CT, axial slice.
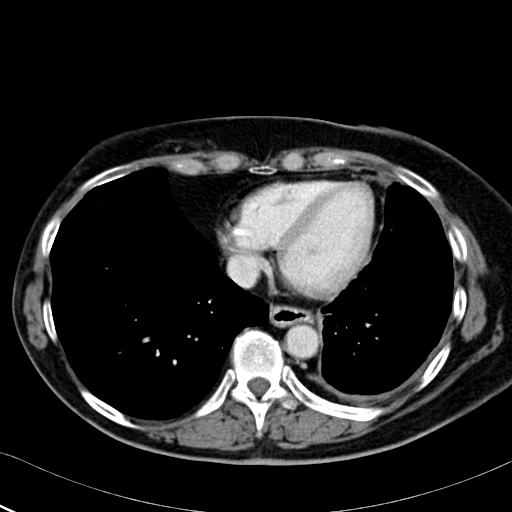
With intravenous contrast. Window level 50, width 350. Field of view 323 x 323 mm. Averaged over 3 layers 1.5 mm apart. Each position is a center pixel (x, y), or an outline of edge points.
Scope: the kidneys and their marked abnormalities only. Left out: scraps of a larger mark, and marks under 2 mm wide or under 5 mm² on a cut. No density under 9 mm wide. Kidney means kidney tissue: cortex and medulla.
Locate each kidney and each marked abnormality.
This slice is about 8 cm above the level of the kidneys and shows no kidney.